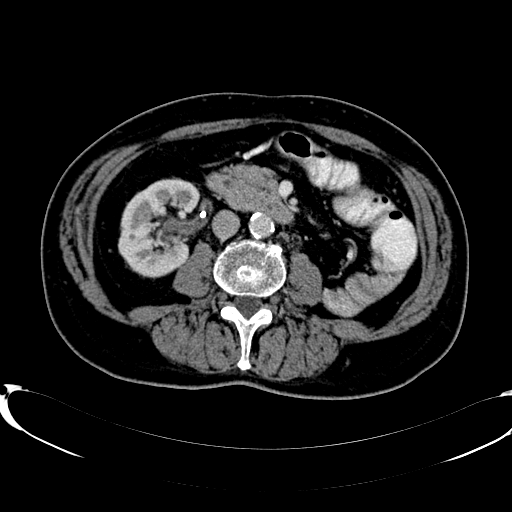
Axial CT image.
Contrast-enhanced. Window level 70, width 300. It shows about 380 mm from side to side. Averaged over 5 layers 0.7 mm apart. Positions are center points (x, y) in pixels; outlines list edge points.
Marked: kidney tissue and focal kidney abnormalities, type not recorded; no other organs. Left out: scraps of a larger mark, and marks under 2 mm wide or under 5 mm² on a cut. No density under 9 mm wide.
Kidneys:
Right kidney tissue: outline (166, 179) (181, 179) (184, 182) (191, 183) (198, 190) (200, 198) (195, 208) (191, 211) (185, 211) (178, 203) (169, 202) (166, 206) (166, 213) (152, 217) (151, 223) (154, 225) (154, 229) (151, 233) (152, 239) (155, 241) (162, 240) (164, 243) (173, 243) (174, 240) (182, 240) (189, 248) (189, 255) (187, 256) (185, 263) (181, 267) (176, 268) (174, 271) (169, 272) (166, 275) (159, 276) (158, 278) (150, 278) (149, 276) (143, 276) (133, 271) (129, 267) (124, 258) (121, 256) (118, 249) (118, 238) (119, 240) (121, 235) (121, 229) (123, 228) (121, 227) (121, 218) (123, 217) (125, 207) (136, 194) (138, 194) (140, 191) (145, 190) (147, 187) (153, 185) (154, 183), cut through its middle third. There is no left kidney.
- Focal lesion of the right kidney, at center (132, 237); only its edge is cut here.